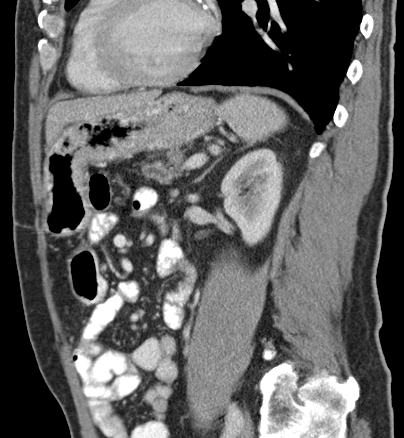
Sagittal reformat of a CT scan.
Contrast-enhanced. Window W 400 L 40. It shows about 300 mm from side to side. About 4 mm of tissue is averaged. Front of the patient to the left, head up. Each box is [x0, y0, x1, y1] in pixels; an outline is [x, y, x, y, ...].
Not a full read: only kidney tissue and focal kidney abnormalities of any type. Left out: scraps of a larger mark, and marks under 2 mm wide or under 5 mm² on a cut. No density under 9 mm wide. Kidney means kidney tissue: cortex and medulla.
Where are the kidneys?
Left kidney tissue: outline [260, 149, 269, 149, 274, 154, 281, 172, 283, 192, 280, 207, 272, 218, 268, 233, 260, 242, 250, 245, 243, 242, 241, 232, 239, 231, 237, 225, 224, 207, 222, 180, 234, 164, 243, 155, 253, 150].
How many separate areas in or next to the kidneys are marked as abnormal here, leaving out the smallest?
None.
The left kidney shows no marked focal abnormality here.